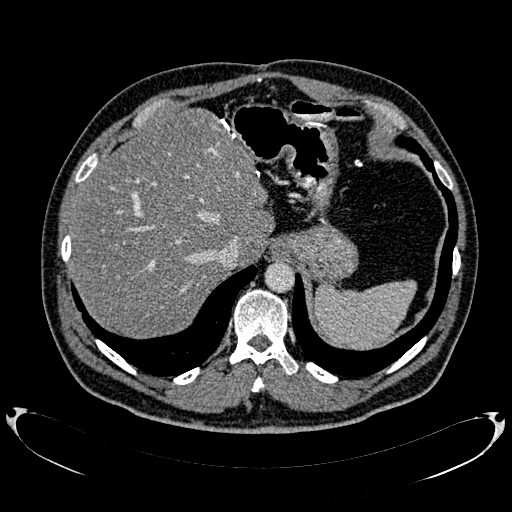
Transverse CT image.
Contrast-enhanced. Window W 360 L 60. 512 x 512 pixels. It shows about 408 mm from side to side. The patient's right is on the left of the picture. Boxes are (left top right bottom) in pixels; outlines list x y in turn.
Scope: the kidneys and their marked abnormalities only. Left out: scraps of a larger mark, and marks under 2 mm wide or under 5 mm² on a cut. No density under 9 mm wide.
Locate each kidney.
The slice lies above the level of the kidneys, by about 6 cm; no kidney tissue is cut.
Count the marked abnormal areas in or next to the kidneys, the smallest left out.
None.